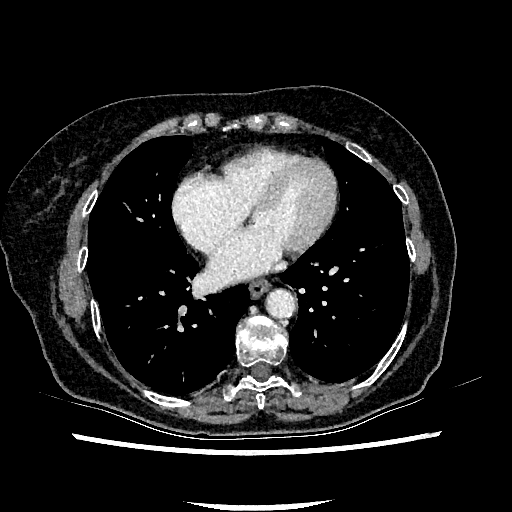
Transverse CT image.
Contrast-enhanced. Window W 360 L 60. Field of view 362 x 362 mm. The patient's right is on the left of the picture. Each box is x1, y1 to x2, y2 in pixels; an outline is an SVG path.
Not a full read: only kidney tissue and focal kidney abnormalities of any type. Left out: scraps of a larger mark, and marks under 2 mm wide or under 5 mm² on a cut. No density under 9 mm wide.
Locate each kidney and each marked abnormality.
The slice lies above the level of the kidneys, by about 9 cm; no kidney tissue is cut.